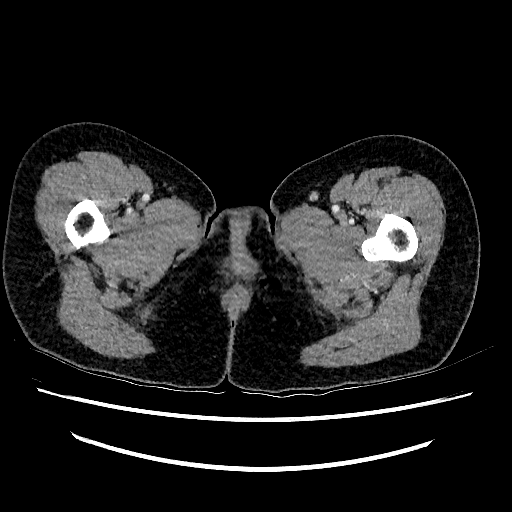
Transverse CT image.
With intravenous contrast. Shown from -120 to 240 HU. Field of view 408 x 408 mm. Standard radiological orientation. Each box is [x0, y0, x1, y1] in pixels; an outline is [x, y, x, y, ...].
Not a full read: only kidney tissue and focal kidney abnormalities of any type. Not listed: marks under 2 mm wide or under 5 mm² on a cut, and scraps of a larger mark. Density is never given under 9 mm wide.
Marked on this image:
The slice lies below the level of the kidneys, by roughly 27 cm; no kidney tissue is cut.